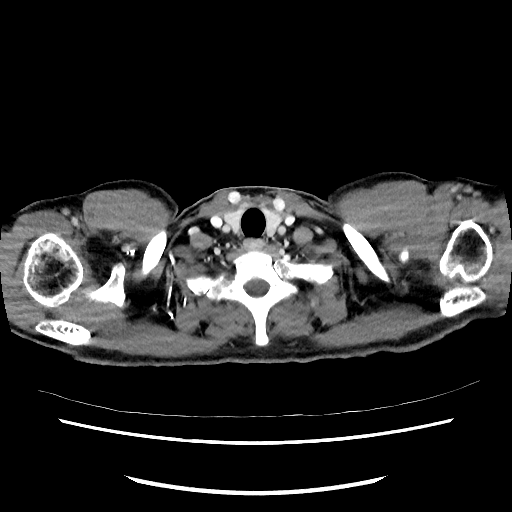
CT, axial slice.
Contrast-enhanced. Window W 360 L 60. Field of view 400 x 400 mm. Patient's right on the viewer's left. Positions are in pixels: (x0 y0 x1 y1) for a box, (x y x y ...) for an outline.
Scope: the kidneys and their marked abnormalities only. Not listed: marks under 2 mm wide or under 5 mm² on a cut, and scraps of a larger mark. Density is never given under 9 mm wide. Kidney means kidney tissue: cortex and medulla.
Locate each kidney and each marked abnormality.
The slice lies above the level of the kidneys, by roughly 29 cm; no kidney tissue is cut.